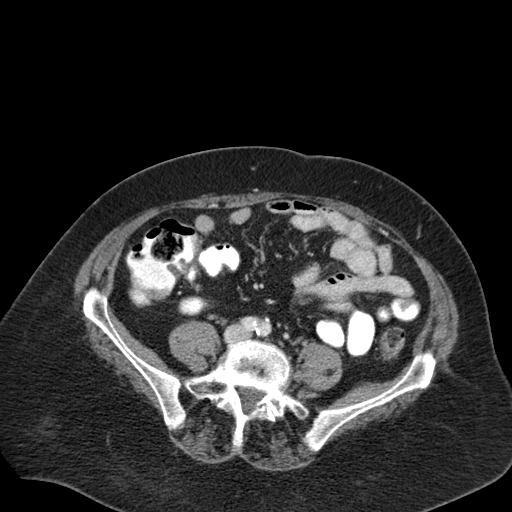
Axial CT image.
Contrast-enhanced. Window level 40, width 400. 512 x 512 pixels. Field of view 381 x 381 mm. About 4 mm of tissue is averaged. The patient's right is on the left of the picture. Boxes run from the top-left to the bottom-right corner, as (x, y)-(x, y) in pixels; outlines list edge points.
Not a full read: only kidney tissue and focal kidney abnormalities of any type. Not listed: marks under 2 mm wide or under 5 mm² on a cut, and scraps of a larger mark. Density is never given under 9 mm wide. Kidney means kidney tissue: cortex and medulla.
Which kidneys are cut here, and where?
No kidney is on this slice, which lies about 4 cm below the level of the kidneys.
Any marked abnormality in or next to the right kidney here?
No.
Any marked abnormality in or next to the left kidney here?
No.